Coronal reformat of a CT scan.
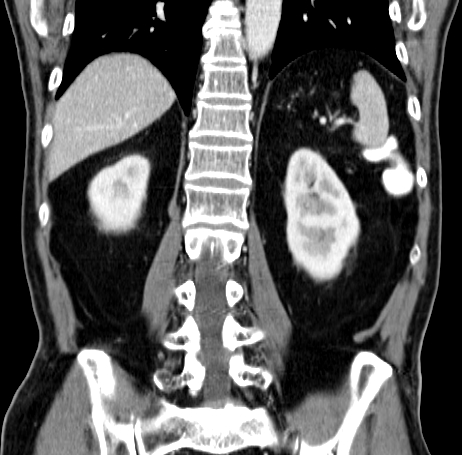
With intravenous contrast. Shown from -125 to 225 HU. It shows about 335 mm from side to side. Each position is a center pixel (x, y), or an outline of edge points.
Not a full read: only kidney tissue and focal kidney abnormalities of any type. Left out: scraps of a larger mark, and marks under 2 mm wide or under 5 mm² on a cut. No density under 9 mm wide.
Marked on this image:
Right kidney tissue: outline (130, 155) (140, 155) (149, 162) (149, 180) (146, 188) (146, 195) (139, 216) (130, 228) (116, 234) (111, 230) (104, 228) (93, 214) (89, 199) (89, 188) (97, 174) (102, 170) (115, 165) (123, 158). Left kidney tissue: outline (305, 148) (311, 149) (319, 154) (331, 167) (347, 191) (355, 208) (360, 224) (358, 239) (348, 252) (343, 262) (341, 270) (337, 275) (328, 280) (318, 280) (314, 278) (302, 267) (293, 257) (287, 240) (288, 213) (285, 207) (285, 184) (288, 172) (288, 165) (293, 153) (298, 149).
No focal abnormality is marked in either kidney on this image.